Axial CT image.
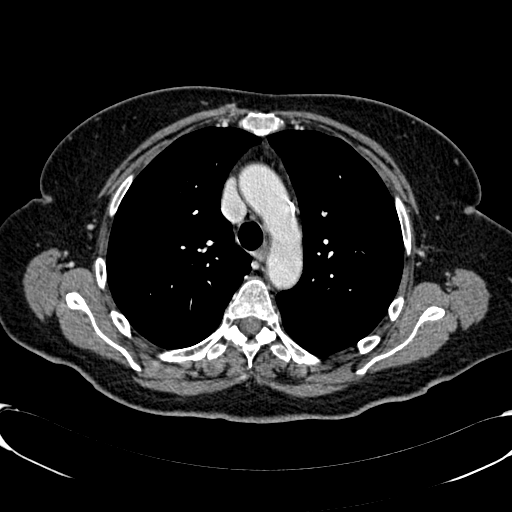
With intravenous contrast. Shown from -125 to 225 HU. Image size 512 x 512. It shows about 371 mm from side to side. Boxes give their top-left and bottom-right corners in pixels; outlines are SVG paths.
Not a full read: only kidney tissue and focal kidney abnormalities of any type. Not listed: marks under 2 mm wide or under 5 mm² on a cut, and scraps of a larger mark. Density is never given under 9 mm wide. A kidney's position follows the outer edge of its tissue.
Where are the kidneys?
The slice lies above the level of the kidneys, by about 16 cm; no kidney tissue is cut.
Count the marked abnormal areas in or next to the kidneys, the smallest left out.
None.